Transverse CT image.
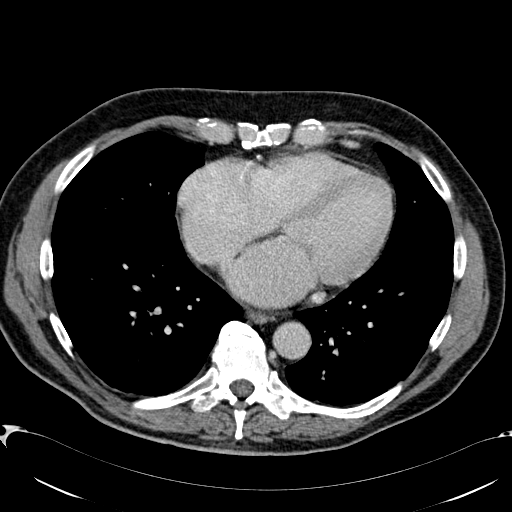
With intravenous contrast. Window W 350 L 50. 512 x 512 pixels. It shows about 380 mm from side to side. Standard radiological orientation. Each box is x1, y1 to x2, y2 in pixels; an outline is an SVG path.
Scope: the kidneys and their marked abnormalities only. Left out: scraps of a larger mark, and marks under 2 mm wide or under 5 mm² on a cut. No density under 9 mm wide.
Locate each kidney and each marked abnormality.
This slice is roughly 10 cm above the level of the kidney and shows no kidney.